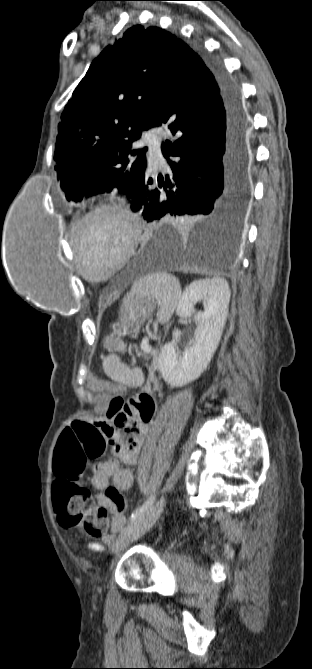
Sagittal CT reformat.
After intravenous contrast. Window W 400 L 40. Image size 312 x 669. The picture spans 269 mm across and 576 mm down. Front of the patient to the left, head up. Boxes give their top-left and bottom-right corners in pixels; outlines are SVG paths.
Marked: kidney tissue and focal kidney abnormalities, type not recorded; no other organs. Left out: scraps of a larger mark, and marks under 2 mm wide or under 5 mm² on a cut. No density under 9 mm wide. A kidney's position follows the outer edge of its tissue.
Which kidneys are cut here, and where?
Left kidney x1=155 y1=275 x2=232 y2=390.
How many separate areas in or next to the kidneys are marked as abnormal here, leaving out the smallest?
None to list on this cut.